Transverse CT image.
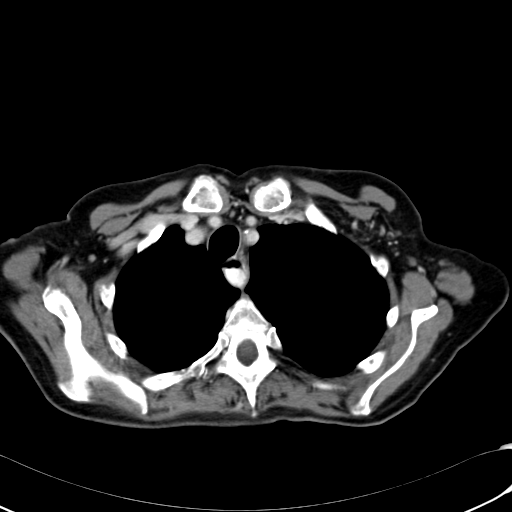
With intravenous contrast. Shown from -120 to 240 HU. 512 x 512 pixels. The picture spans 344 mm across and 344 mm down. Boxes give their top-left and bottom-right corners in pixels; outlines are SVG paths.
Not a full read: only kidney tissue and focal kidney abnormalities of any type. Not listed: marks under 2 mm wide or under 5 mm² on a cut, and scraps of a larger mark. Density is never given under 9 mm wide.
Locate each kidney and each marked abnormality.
This slice is roughly 20 cm above the level of the kidneys and shows no kidney.